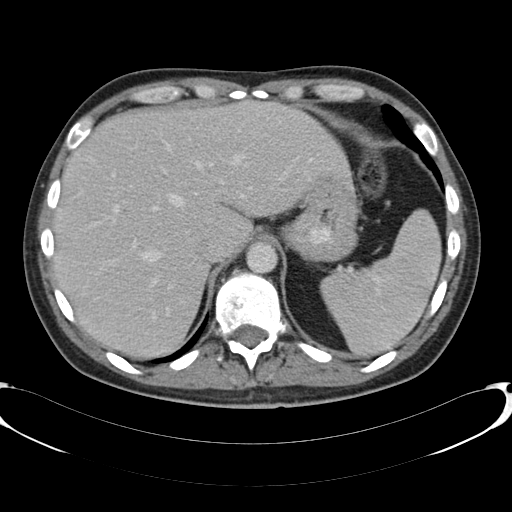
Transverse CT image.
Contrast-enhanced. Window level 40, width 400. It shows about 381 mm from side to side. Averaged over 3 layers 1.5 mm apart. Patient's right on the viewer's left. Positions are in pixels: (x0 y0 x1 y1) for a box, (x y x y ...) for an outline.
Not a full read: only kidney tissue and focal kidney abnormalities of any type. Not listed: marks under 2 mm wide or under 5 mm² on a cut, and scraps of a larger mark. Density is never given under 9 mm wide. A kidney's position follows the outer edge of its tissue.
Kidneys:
This slice is less than 3 cm above the level of the kidneys and shows no kidney.